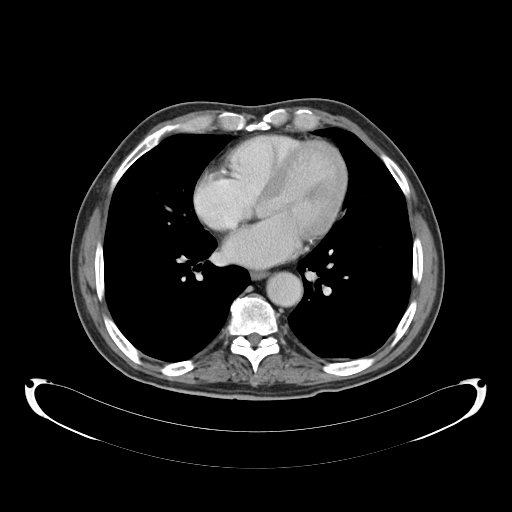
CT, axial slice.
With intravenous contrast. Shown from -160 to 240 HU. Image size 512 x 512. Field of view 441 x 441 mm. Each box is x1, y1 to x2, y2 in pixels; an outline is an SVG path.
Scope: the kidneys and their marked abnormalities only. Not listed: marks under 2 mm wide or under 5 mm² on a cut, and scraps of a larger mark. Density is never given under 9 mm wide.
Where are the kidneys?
The slice lies above the level of the kidneys, by about 9 cm; no kidney tissue is cut.
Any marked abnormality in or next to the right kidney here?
No.
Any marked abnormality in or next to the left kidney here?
No.